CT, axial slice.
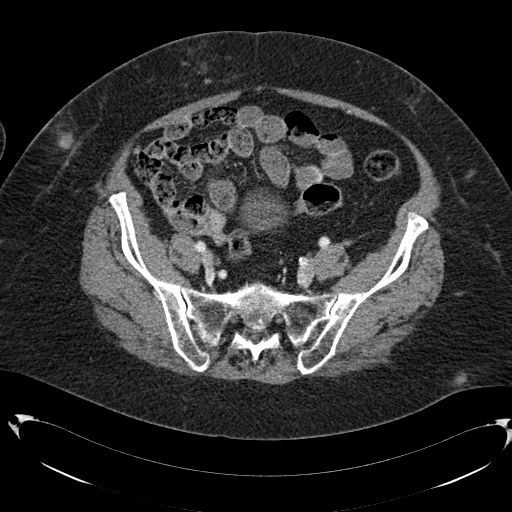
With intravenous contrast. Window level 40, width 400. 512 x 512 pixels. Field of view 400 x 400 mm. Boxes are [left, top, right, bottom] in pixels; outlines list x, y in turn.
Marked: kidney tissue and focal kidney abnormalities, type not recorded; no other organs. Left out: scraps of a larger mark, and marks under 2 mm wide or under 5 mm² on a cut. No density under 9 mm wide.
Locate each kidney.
The slice lies below the level of the kidneys, by roughly 6 cm; no kidney tissue is cut.
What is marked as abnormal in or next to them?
None.